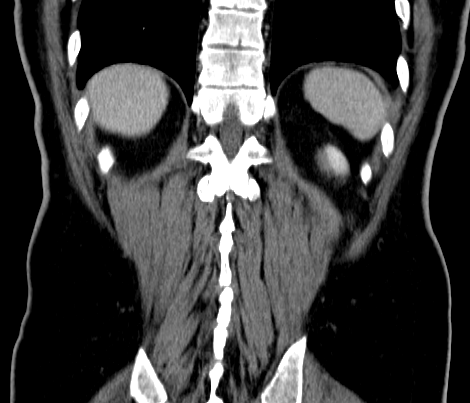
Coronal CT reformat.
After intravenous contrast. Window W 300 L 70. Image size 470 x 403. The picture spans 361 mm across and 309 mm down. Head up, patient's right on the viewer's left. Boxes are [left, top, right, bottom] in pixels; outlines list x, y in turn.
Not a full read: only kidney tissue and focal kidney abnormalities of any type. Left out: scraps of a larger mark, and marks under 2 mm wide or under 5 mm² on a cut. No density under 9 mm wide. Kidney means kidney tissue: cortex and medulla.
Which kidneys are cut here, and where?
The right kidney is not seen on this cut. Left kidney tissue: outline [327, 145, 334, 145, 343, 153, 347, 159, 349, 165, 349, 173, 347, 176, 336, 176, 333, 172, 331, 172, 323, 167, 321, 159, 321, 152].
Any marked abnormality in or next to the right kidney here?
No.
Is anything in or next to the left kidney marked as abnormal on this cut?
No. No lesion is recorded in the left kidney on this cut.